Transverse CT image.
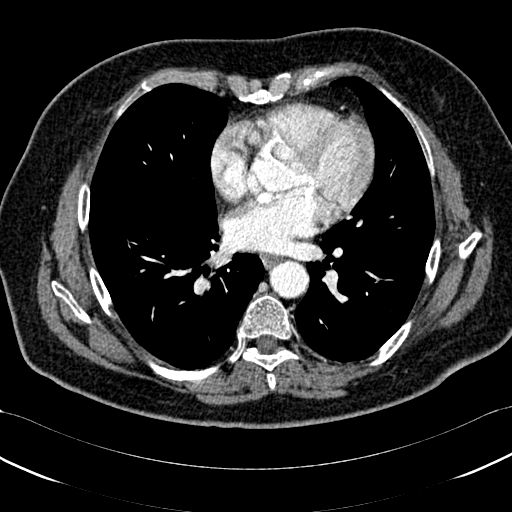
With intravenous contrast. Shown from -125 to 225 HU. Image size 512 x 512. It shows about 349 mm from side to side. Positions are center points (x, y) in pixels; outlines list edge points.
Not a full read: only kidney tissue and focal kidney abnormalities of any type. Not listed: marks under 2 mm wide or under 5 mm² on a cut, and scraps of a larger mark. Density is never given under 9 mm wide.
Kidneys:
No kidney is on this slice, which lies roughly 9 cm above the level of the kidneys.